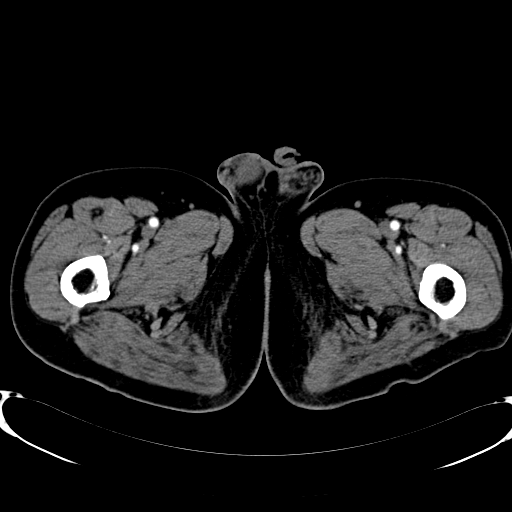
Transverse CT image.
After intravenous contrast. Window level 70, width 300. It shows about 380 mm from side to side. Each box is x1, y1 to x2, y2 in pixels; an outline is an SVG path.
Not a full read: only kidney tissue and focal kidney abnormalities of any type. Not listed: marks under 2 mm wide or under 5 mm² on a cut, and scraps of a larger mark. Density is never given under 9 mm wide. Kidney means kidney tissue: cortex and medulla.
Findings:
This slice is roughly 28 cm below the level of the kidneys and shows no kidney.